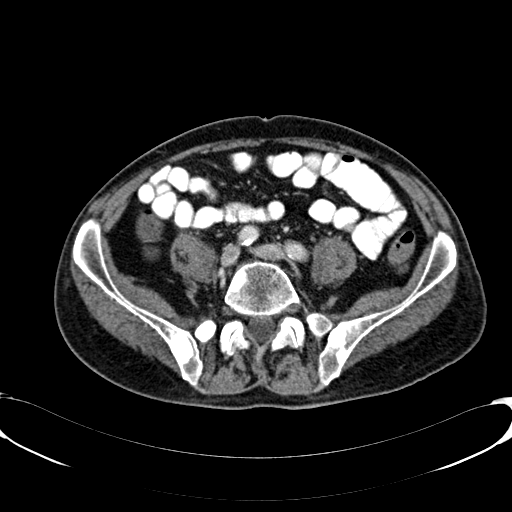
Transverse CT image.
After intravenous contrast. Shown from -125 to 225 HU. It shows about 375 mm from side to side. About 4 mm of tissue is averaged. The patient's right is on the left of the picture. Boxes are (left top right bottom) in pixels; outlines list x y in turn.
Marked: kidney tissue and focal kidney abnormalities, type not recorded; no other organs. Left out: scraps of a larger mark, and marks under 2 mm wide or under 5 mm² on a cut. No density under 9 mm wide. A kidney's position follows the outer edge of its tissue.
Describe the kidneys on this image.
No kidney is on this slice, which lies roughly 6 cm below the level of the kidneys.